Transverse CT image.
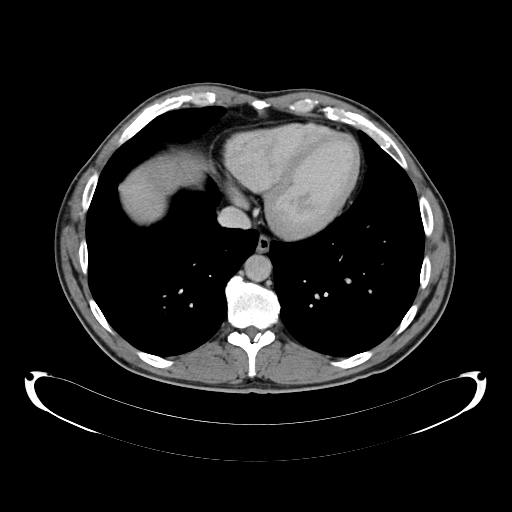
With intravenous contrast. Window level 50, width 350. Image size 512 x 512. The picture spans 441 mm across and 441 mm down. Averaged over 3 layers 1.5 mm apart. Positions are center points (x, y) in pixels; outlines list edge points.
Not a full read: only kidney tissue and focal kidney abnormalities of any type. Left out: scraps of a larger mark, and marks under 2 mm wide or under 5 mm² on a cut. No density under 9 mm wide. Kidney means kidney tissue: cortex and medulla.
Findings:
This slice is roughly 7 cm above the level of the kidneys and shows no kidney.